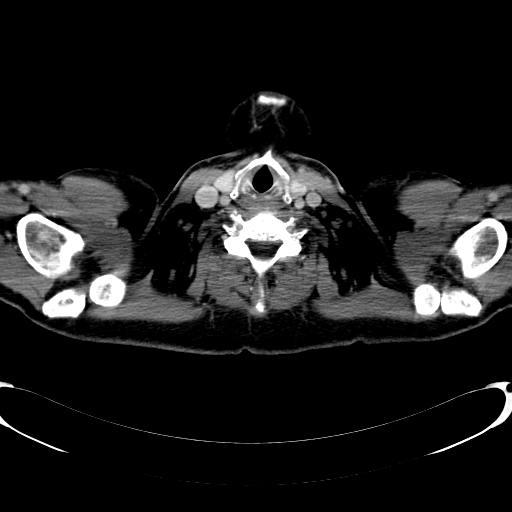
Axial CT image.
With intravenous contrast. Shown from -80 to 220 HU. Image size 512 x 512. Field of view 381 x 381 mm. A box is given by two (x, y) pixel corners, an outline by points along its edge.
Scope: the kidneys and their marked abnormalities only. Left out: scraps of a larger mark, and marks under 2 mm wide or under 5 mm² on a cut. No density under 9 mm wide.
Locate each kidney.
The slice lies above the level of the kidneys, by roughly 27 cm; no kidney tissue is cut.
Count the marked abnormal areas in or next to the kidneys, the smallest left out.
None.